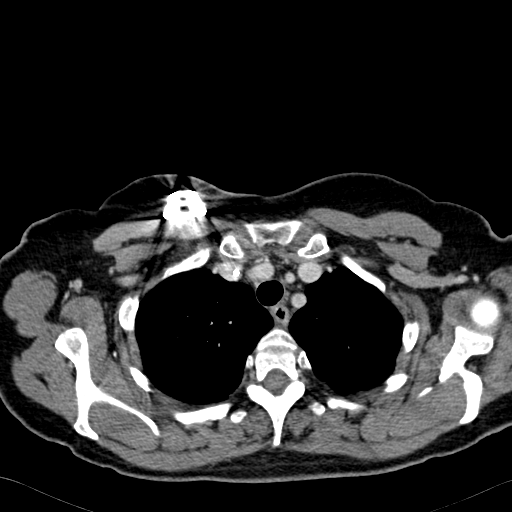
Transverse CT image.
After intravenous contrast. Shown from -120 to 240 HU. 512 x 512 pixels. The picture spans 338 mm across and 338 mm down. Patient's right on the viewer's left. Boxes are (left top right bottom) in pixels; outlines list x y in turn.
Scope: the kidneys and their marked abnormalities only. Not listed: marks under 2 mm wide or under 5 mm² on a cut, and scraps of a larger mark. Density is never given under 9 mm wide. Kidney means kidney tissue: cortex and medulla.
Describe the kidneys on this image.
No kidney is on this slice, which lies roughly 20 cm above the level of the kidneys.